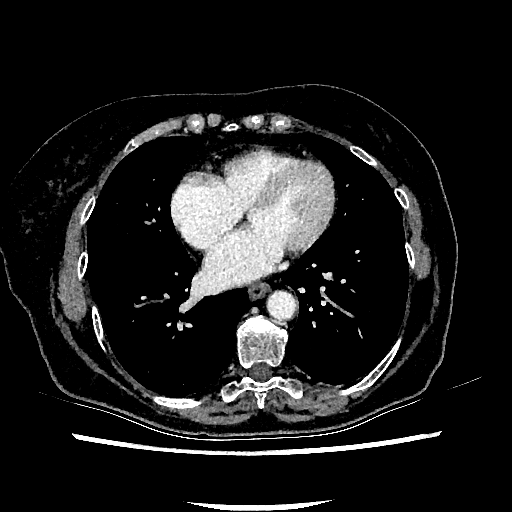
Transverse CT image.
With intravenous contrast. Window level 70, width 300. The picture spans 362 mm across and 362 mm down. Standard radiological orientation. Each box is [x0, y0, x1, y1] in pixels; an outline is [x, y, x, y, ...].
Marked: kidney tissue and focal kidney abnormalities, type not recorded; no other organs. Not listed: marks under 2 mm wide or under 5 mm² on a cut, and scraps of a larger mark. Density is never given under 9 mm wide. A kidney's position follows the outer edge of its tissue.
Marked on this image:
This slice is roughly 9 cm above the level of the kidneys and shows no kidney.